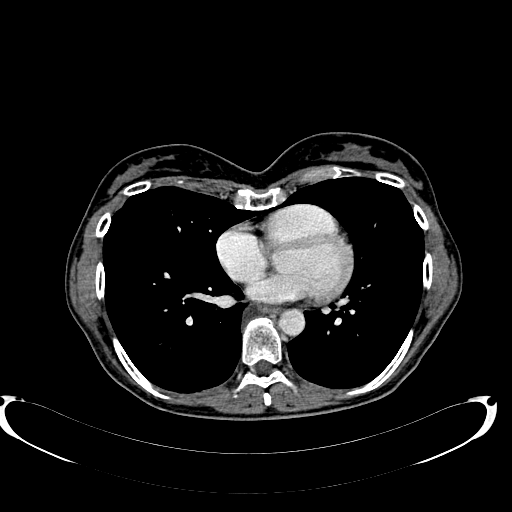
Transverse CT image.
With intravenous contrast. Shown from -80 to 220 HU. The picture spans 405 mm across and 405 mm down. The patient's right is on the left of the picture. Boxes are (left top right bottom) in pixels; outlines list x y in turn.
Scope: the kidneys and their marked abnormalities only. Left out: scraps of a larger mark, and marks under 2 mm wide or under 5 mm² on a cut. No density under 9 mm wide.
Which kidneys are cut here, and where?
No kidney is on this slice, which lies about 10 cm above the level of the kidney.
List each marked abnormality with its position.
None.